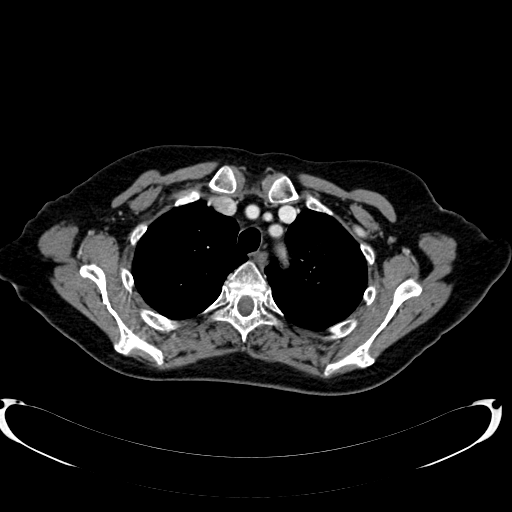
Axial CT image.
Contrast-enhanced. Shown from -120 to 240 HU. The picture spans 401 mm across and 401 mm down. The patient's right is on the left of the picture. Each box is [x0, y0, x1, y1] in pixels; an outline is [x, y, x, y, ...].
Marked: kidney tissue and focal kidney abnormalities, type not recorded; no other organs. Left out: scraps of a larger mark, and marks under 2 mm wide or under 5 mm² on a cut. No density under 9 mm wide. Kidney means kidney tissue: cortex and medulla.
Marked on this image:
No kidney is on this slice, which lies about 19 cm above the level of the kidneys.